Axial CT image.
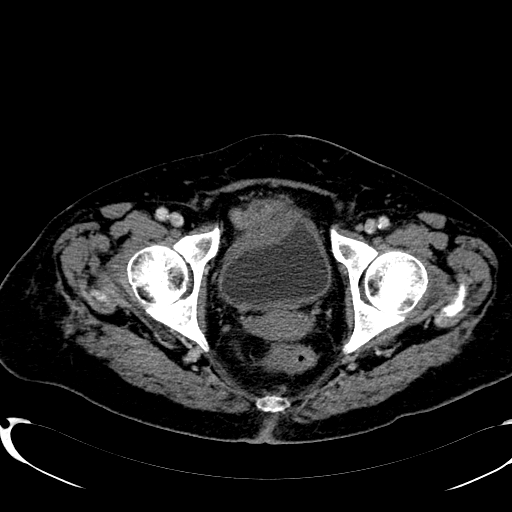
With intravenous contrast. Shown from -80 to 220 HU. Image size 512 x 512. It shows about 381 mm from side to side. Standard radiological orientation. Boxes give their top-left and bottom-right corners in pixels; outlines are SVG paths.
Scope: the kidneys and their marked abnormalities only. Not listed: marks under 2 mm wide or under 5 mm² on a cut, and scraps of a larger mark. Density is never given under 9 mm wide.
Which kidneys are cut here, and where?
The slice lies below the level of the kidneys, by about 15 cm; no kidney tissue is cut.
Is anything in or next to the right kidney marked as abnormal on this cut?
No.
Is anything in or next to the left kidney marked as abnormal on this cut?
No.